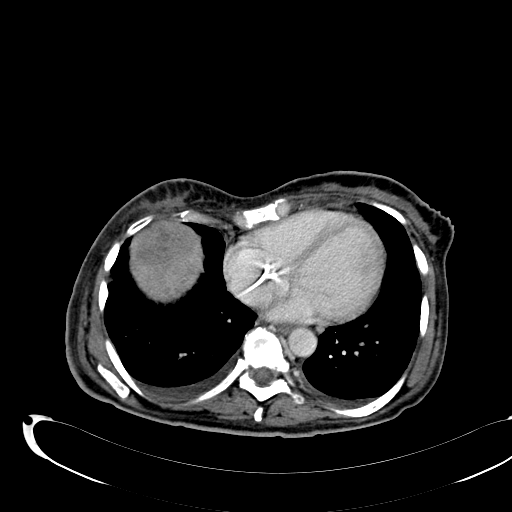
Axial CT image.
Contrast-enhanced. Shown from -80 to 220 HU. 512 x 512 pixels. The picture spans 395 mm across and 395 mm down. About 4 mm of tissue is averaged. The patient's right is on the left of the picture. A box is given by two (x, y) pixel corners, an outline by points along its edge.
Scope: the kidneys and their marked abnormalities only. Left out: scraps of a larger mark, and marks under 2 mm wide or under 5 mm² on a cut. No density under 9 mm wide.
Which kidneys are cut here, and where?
The slice lies above the level of the kidneys, by roughly 6 cm; no kidney tissue is cut.
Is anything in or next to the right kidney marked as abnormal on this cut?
No.
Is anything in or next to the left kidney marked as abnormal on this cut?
No.